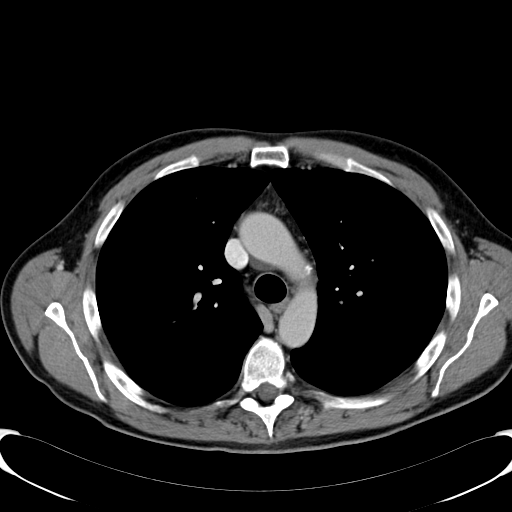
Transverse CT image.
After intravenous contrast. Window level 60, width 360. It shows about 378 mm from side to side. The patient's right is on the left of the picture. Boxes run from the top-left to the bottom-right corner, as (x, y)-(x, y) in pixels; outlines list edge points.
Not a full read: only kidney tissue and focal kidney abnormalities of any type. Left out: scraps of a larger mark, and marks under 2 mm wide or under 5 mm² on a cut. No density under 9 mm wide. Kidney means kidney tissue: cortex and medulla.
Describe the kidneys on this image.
This slice is roughly 20 cm above the level of the kidney and shows no kidney.